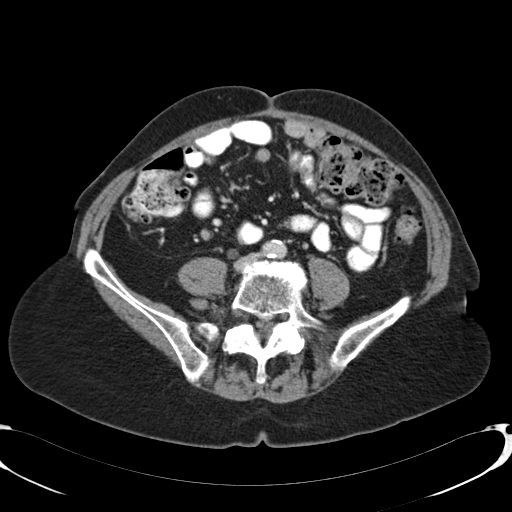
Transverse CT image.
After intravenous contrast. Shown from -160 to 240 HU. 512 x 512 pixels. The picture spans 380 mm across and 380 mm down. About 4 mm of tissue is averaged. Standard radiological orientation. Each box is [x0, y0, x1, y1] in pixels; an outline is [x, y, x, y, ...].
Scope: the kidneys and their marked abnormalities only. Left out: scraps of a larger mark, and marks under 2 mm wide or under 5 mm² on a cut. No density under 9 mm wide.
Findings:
No kidney is on this slice, which lies about 3 cm below the level of the kidneys.